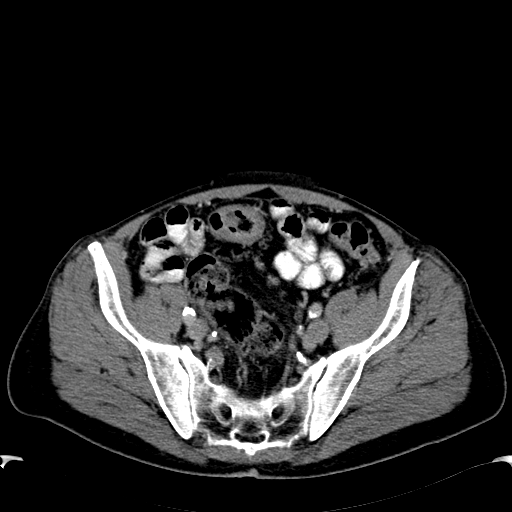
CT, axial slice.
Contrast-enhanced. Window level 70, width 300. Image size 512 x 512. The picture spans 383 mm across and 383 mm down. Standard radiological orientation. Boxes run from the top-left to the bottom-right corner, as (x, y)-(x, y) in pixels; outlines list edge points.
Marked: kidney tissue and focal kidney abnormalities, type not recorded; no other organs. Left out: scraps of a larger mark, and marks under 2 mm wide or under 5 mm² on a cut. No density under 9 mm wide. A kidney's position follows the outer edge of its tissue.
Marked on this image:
No kidney is on this slice, which lies roughly 10 cm below the level of the kidneys.